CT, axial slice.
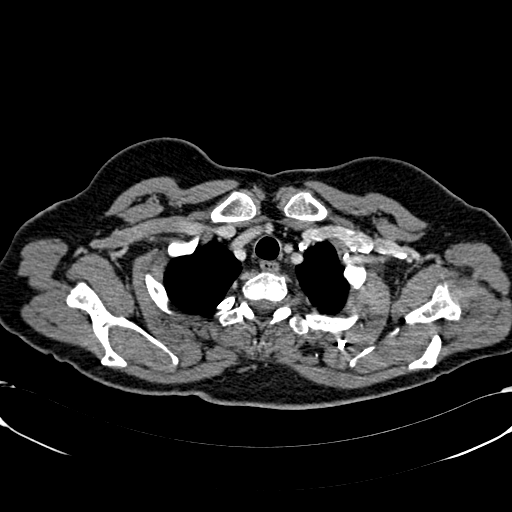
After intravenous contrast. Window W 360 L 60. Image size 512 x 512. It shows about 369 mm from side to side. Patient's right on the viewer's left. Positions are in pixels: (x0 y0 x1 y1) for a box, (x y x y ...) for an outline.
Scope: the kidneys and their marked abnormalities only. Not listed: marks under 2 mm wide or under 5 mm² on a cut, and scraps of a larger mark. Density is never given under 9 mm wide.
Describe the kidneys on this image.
No kidney is on this slice, which lies about 23 cm above the level of the kidneys.